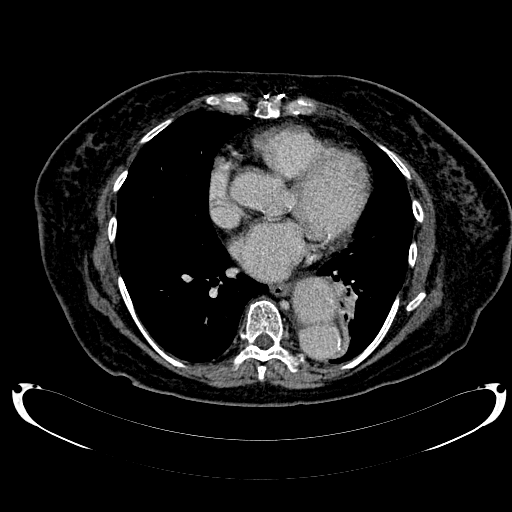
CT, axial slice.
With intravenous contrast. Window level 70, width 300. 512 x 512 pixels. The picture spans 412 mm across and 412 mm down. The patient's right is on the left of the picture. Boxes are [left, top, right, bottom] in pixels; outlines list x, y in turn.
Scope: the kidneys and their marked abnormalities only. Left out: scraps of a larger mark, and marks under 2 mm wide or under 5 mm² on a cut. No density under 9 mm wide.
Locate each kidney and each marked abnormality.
No kidney is on this slice, which lies about 11 cm above the level of the kidneys.